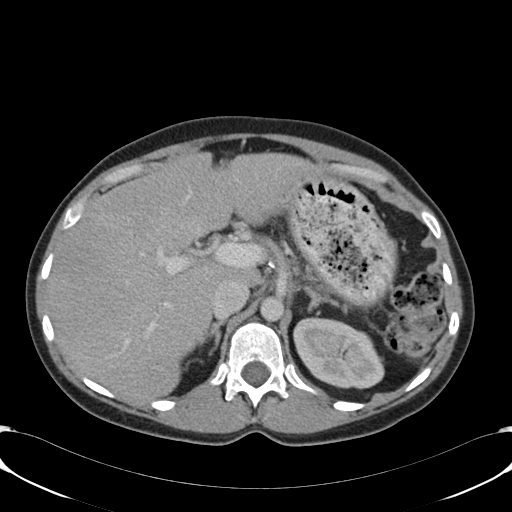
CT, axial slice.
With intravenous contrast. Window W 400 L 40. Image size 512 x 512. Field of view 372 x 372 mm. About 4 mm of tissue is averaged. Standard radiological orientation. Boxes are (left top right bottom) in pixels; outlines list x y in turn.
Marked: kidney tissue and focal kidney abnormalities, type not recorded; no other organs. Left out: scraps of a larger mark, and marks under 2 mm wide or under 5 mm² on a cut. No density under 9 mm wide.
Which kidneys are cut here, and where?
The right kidney is not seen on this cut. The left renal parenchyma is at (291 316 386 391), cut through its upper pole.
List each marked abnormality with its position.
No focal abnormality is marked in the left kidney on this image.